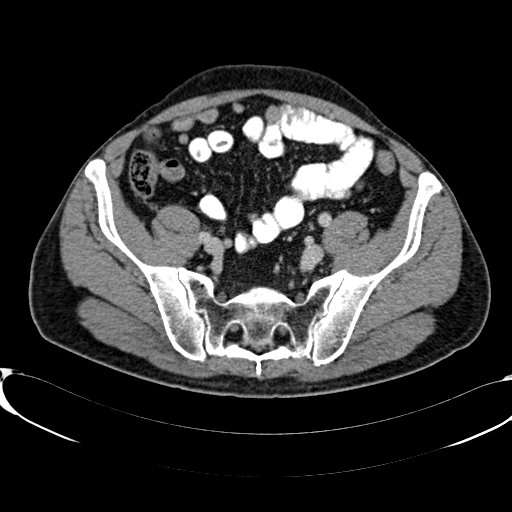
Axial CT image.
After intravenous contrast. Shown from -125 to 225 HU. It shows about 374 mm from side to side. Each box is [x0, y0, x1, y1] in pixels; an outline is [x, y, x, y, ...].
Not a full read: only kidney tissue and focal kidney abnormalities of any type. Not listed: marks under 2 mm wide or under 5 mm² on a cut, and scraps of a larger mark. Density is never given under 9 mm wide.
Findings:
No kidney is on this slice, which lies roughly 10 cm below the level of the kidneys.